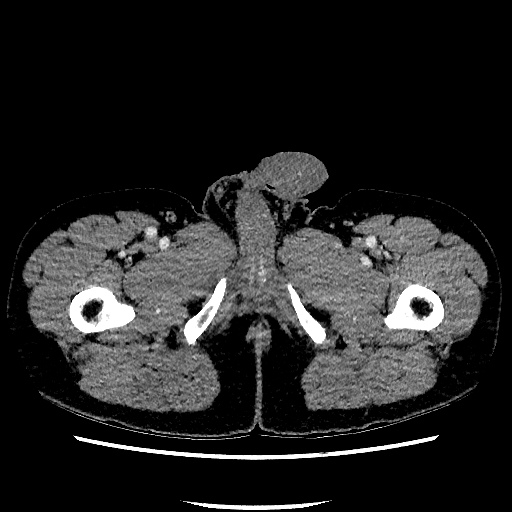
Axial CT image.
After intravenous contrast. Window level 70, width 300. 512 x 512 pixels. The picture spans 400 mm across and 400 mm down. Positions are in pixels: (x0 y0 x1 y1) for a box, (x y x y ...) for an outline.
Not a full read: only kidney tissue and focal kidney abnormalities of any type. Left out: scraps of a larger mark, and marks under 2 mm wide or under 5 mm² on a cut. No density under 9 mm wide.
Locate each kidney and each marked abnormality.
The slice lies below the level of the kidneys, by about 26 cm; no kidney tissue is cut.